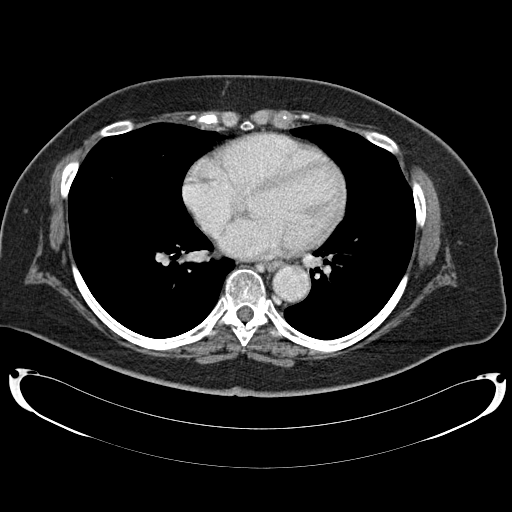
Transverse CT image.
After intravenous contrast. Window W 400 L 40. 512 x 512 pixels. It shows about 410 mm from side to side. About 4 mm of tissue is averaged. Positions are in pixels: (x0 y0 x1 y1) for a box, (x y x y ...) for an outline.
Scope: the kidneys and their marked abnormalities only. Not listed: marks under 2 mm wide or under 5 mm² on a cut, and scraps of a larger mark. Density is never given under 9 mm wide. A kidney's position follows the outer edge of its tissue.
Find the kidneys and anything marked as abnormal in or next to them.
No kidney is on this slice, which lies about 15 cm above the level of the kidney.